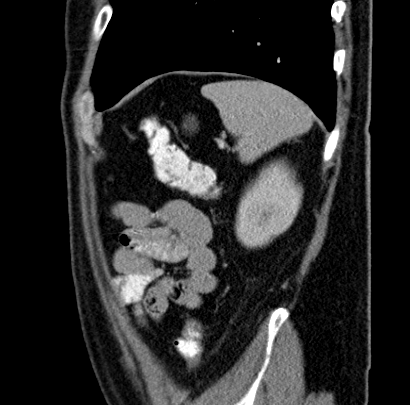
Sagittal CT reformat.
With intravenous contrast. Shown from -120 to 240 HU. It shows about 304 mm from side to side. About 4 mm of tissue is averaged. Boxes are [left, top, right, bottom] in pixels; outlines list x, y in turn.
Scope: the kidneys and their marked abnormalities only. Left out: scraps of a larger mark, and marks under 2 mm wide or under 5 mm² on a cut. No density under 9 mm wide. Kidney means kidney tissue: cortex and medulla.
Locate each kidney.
Left kidney tissue: outline [279, 159, 283, 159, 288, 162, 295, 169, 297, 173, 297, 178, 303, 187, 303, 201, 295, 220, 287, 231, 265, 247, 254, 250, 247, 249, 238, 240, 235, 233, 235, 220, 237, 217, 239, 202, 247, 186, 257, 177, 261, 169, 271, 162].
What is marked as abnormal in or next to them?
The left kidney shows no marked abnormality here.